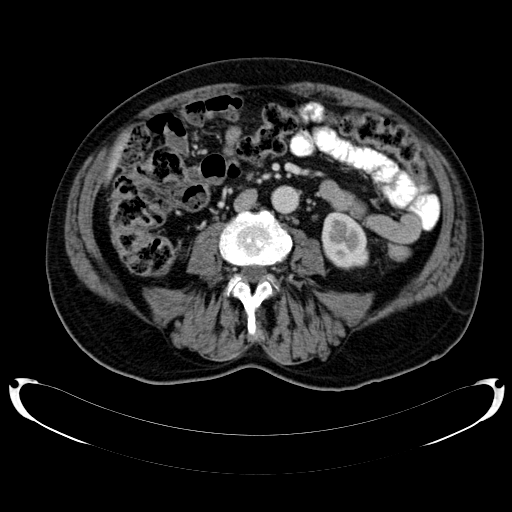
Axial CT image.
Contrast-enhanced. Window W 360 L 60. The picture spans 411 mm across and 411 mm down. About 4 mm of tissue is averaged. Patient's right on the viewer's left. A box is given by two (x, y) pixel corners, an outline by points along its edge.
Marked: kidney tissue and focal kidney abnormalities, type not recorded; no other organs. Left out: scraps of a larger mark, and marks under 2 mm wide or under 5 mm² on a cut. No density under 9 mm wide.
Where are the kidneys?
No right kidney on this image. Left kidney tissue: (319, 210)-(371, 270), at the level of its lower pole.
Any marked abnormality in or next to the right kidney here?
No.
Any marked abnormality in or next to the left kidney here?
No. The left kidney shows no marked focal lesion here.